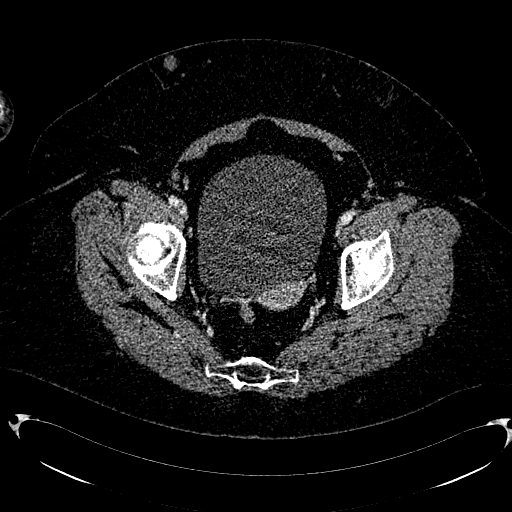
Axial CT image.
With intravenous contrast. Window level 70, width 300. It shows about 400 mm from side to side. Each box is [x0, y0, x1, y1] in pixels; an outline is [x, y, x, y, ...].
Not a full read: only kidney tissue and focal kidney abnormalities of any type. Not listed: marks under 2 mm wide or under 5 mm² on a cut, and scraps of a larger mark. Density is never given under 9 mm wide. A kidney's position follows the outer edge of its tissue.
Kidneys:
No kidney is on this slice, which lies about 11 cm below the level of the kidneys.